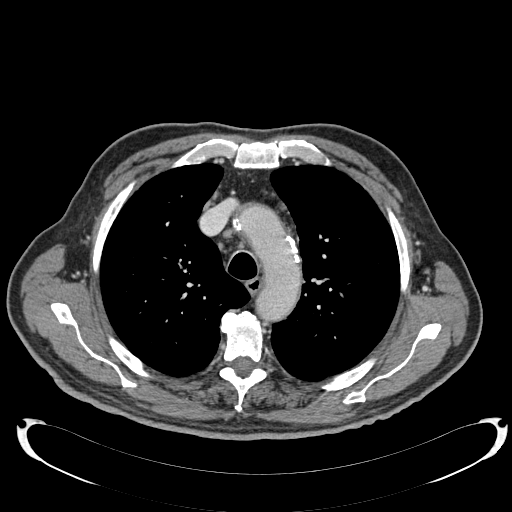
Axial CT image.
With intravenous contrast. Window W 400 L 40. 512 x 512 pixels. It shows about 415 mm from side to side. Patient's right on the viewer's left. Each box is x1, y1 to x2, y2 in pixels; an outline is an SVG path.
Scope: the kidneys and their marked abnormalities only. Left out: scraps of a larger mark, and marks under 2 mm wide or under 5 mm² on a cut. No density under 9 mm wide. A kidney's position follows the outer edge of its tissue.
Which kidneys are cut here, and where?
This slice is roughly 24 cm above the level of the kidneys and shows no kidney.
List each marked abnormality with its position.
None.